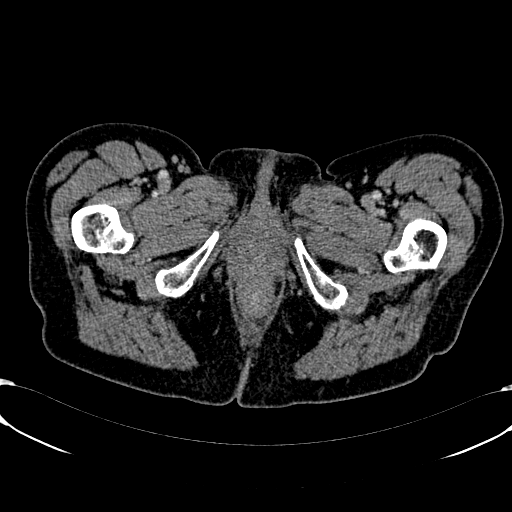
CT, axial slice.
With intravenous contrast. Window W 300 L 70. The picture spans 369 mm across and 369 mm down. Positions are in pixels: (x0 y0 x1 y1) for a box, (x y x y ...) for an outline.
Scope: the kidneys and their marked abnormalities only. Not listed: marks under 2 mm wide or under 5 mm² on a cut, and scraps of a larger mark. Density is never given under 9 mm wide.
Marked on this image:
This slice is roughly 22 cm below the level of the kidneys and shows no kidney.